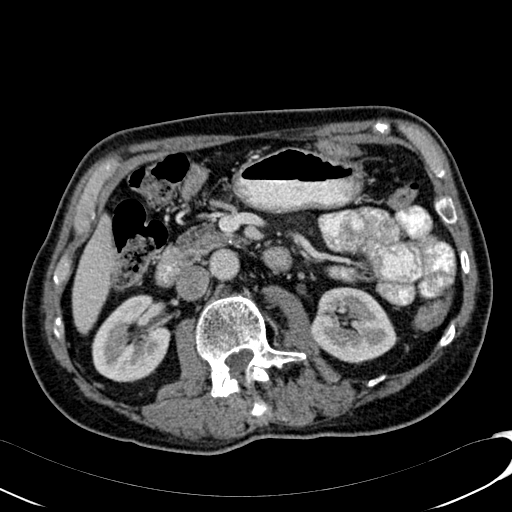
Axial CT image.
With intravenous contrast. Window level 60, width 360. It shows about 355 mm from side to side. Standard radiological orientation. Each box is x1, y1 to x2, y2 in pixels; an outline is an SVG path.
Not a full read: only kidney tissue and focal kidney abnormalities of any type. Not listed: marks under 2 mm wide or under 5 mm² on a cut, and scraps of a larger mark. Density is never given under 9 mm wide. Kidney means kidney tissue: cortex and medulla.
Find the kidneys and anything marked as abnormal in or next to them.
Right kidney tissue: outline M137 297H148L150 299V303L143 311L138 314L137 319L126 332L124 337V342L128 345L134 346L138 349L144 343L149 334L159 328H165L168 330L167 350L159 363L149 373L130 381H118L104 375L97 368L94 357V346L99 331L109 318L123 303Z, cut through its mid portion. Left kidney tissue: outline M338 289H359L365 291L385 312L387 319L390 322L392 328L394 329L396 335L395 344H392L387 350L375 357L368 358L356 363L344 361L335 355L331 354L325 348L322 347L313 335V324L321 311V298L329 291Z.
No focal abnormality is recorded in either kidney on this cut.